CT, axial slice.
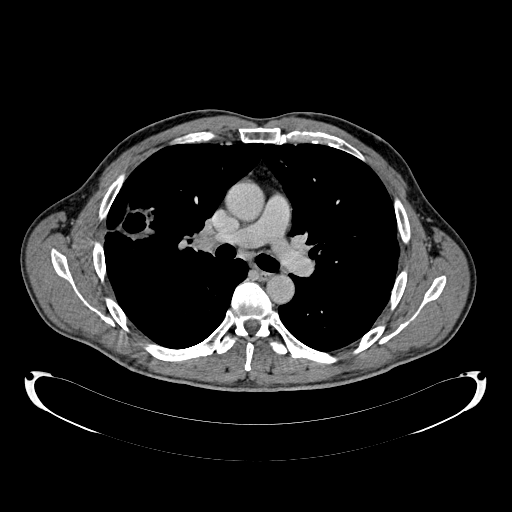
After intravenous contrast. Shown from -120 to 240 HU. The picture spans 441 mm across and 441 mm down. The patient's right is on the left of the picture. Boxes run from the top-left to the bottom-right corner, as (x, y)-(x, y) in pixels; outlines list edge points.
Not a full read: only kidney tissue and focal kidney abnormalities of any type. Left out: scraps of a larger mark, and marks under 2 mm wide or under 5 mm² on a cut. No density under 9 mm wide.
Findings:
This slice is roughly 17 cm above the level of the kidneys and shows no kidney.